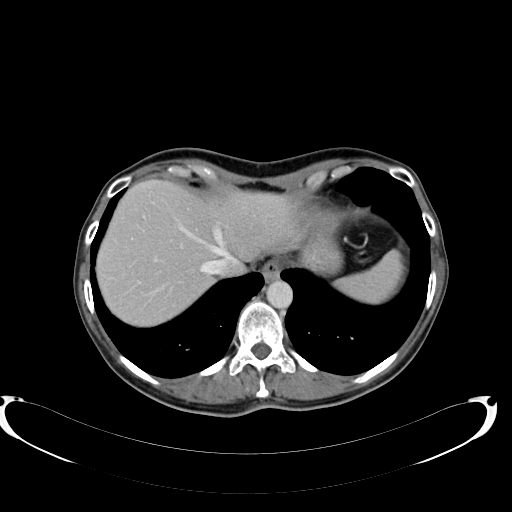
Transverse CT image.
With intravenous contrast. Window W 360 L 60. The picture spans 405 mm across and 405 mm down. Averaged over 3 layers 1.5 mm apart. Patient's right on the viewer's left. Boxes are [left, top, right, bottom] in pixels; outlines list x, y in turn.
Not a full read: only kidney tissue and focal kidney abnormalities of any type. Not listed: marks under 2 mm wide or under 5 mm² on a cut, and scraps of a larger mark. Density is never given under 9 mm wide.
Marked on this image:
This slice is about 3 cm above the level of the kidney and shows no kidney.